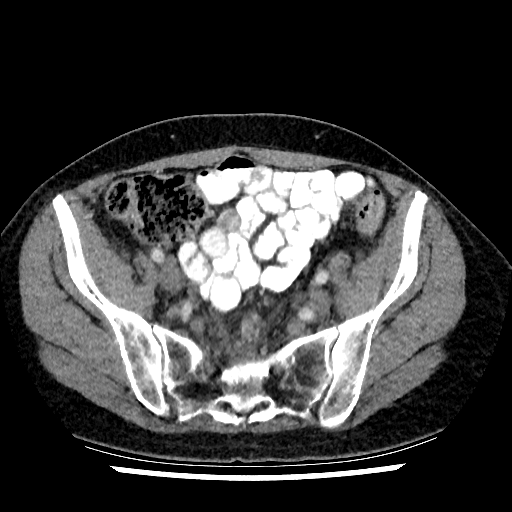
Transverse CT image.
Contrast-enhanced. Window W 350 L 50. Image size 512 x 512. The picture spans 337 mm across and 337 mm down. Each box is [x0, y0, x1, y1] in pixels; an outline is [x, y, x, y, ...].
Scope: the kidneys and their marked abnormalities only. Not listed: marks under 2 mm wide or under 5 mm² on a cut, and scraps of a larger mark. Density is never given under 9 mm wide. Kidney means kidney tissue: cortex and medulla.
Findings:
The slice lies below the level of the kidneys, by about 10 cm; no kidney tissue is cut.